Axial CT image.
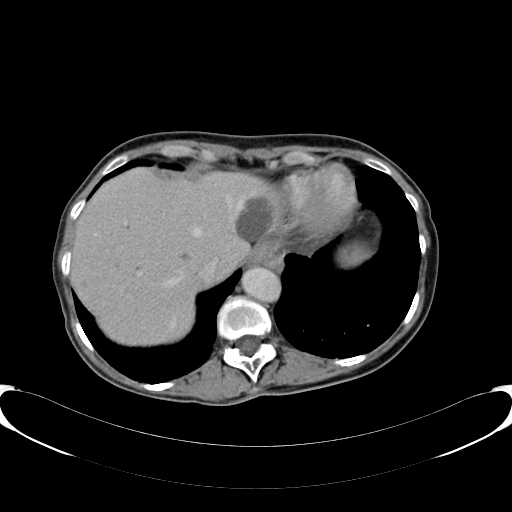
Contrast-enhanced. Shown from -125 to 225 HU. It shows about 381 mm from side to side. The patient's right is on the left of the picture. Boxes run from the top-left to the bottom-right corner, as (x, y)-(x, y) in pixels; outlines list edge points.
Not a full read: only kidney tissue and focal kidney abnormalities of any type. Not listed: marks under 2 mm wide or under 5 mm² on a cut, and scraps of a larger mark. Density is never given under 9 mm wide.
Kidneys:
This slice is roughly 3 cm above the level of the kidneys and shows no kidney.